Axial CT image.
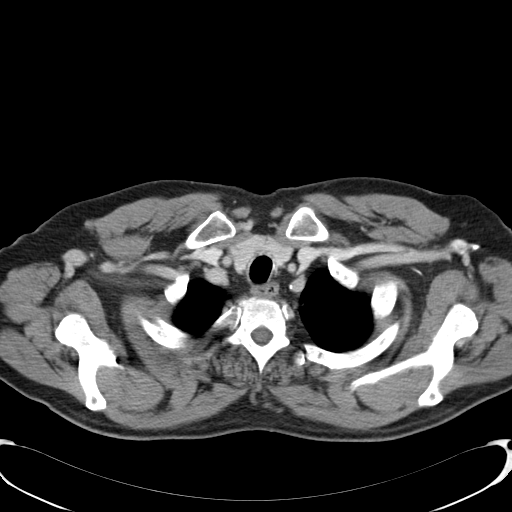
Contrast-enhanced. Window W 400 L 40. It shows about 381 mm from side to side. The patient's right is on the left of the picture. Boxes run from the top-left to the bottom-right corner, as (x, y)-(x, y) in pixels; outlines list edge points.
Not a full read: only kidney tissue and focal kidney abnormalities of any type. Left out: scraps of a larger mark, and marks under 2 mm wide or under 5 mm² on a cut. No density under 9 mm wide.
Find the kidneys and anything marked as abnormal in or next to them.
This slice is about 27 cm above the level of the kidneys and shows no kidney.